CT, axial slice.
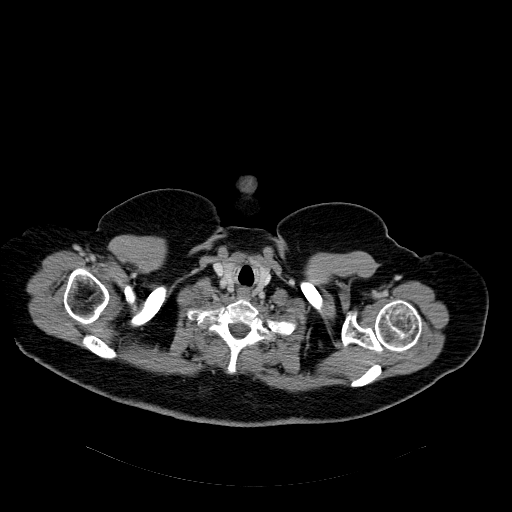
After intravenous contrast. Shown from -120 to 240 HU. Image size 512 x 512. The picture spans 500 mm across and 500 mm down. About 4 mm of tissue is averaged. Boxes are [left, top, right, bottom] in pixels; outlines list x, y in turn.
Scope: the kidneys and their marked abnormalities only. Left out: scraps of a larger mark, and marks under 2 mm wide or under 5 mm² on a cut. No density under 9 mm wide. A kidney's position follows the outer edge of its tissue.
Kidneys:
This slice is roughly 26 cm above the level of the kidneys and shows no kidney.